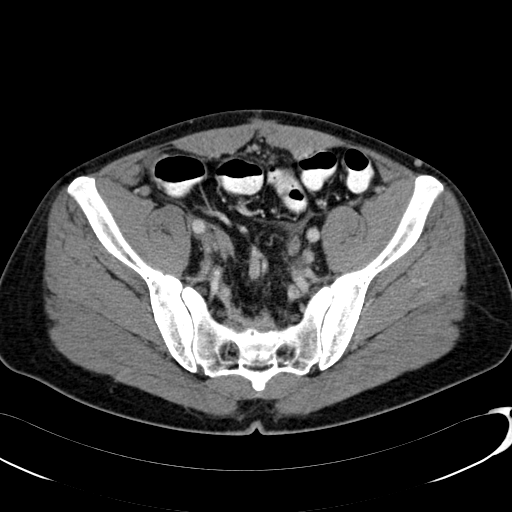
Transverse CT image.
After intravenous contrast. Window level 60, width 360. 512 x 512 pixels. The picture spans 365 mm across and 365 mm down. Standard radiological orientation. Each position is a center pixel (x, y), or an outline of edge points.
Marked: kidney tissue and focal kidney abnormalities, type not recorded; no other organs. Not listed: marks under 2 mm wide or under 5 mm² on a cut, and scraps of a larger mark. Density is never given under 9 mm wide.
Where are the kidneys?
No kidney is on this slice, which lies about 12 cm below the level of the kidneys.
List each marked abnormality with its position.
None.